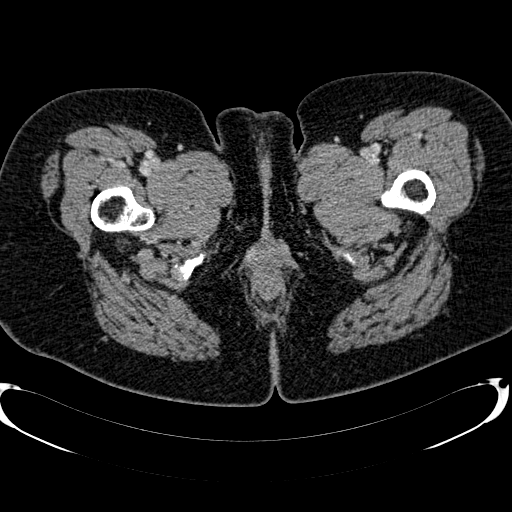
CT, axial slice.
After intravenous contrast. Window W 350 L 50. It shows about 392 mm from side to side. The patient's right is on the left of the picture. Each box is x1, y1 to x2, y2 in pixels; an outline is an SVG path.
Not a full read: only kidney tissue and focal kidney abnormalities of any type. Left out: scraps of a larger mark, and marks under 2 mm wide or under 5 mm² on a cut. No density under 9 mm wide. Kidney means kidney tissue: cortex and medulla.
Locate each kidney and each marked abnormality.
The slice lies below the level of the kidneys, by about 22 cm; no kidney tissue is cut.